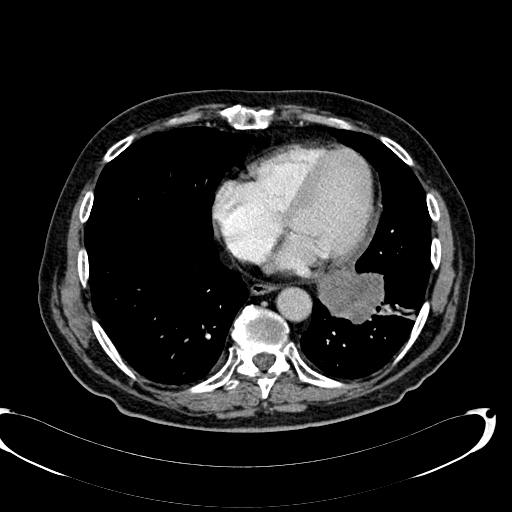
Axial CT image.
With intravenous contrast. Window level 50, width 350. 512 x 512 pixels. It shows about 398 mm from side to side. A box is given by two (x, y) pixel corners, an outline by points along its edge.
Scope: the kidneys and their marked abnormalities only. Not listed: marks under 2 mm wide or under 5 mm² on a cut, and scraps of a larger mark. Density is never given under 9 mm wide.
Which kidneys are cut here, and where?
No kidney is on this slice, which lies about 9 cm above the level of the kidneys.
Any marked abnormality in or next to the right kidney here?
No.
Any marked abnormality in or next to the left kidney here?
No.